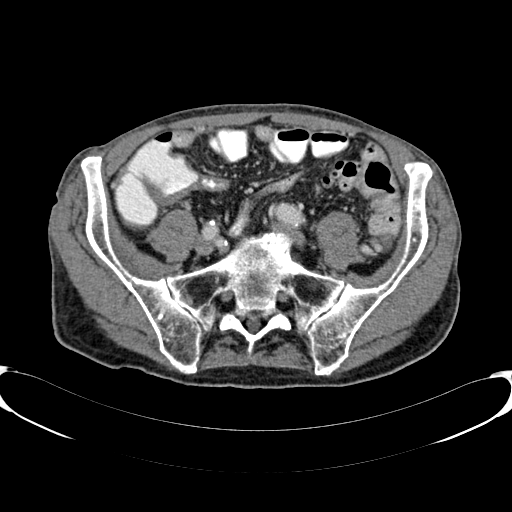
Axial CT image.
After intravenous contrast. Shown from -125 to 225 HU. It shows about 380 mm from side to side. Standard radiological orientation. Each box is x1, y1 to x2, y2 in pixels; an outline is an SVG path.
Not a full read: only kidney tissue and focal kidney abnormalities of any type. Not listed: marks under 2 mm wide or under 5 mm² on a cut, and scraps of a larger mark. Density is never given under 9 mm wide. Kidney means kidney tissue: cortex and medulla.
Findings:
No kidney is on this slice, which lies about 10 cm below the level of the kidneys.